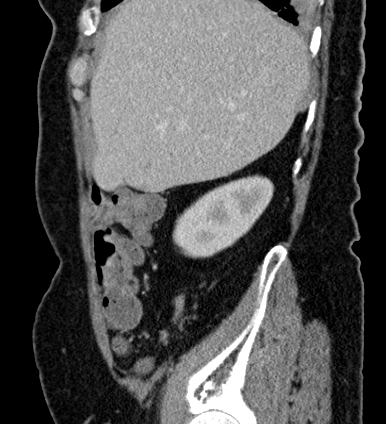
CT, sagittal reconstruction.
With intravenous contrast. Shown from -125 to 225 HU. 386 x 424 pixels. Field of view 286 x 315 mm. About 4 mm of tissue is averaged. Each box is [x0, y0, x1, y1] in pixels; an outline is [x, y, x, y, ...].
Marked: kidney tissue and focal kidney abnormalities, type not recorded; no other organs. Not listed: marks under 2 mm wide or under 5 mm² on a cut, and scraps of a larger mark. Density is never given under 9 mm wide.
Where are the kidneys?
Right kidney tissue: outline [254, 176, 262, 176, 268, 179, 273, 184, 273, 195, 256, 222, 240, 239, 229, 246, 219, 250, 216, 253, 204, 257, 196, 257, 190, 255, 174, 241, 174, 232, 178, 227, 178, 221, 180, 217, 209, 192, 237, 179].
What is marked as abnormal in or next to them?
The right kidney shows no marked focal abnormality here.